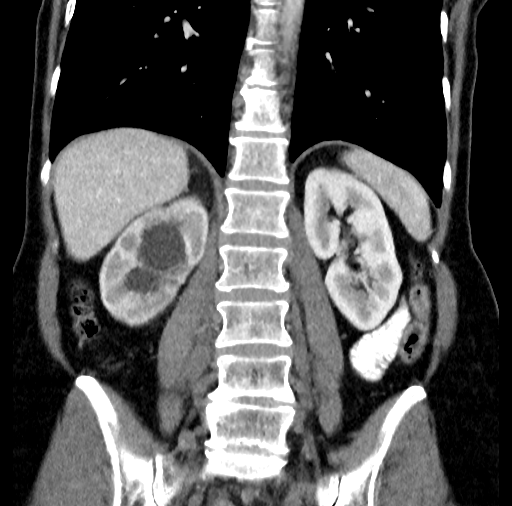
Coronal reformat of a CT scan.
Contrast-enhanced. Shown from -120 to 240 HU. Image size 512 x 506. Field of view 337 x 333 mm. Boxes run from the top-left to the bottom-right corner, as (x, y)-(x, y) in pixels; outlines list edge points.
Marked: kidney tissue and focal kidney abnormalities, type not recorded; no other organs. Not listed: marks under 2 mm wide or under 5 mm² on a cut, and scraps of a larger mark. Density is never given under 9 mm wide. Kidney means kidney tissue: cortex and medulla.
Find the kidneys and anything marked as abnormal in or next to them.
Right kidney tissue: (97, 198)-(210, 328). Left kidney tissue: (302, 167)-(405, 332).
No focal abnormality is marked in either kidney on this image.